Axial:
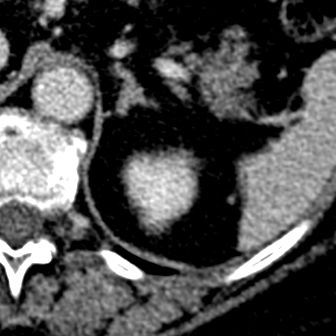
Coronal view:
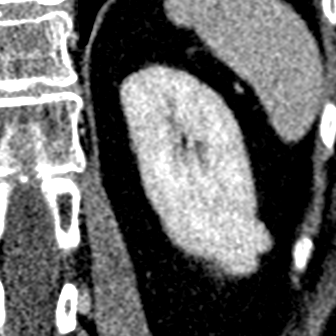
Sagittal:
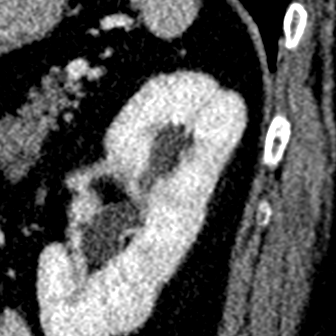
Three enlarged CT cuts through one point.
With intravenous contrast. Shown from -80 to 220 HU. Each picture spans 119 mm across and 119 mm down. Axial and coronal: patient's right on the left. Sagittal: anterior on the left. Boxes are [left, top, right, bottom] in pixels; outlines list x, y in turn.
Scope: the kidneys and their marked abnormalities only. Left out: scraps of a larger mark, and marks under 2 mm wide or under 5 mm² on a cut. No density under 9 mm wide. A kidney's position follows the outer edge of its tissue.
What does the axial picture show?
Left kidney [123, 154, 199, 229], at the level of its upper pole.
No focal lesion is recorded in the left kidney on this cut.
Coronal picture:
Left kidney tissue: [118, 62, 272, 272].
No focal abnormality is marked in the left kidney on this image.
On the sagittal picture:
Left kidney tissue: [34, 69, 249, 335].
The left kidney shows no marked focal lesion here.